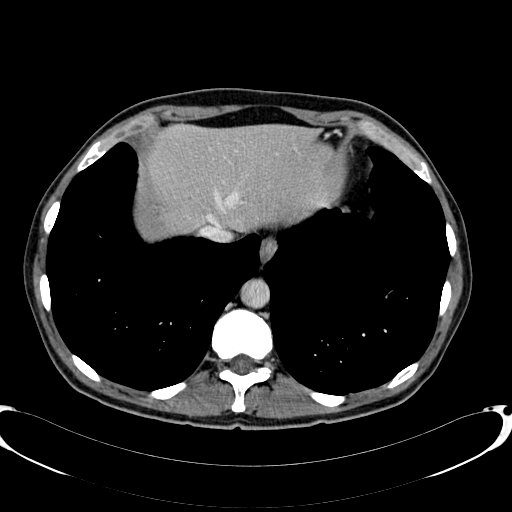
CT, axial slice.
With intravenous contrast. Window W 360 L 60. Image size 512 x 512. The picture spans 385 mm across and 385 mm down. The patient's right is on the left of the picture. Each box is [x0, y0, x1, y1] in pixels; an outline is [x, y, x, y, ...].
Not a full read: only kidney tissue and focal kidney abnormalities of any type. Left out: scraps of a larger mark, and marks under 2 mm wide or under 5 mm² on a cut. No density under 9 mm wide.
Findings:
No kidney is on this slice, which lies about 5 cm above the level of the kidneys.